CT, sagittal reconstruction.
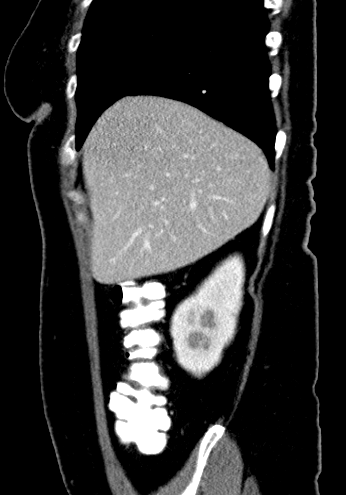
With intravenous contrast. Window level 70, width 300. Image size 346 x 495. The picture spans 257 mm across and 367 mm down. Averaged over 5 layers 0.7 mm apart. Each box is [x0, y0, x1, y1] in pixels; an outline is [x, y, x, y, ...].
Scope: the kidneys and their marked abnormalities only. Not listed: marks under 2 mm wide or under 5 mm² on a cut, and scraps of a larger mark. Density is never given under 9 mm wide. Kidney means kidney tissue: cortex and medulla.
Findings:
Right kidney tissue: [167, 252, 247, 381].
No focal abnormality is marked in the right kidney on this image.